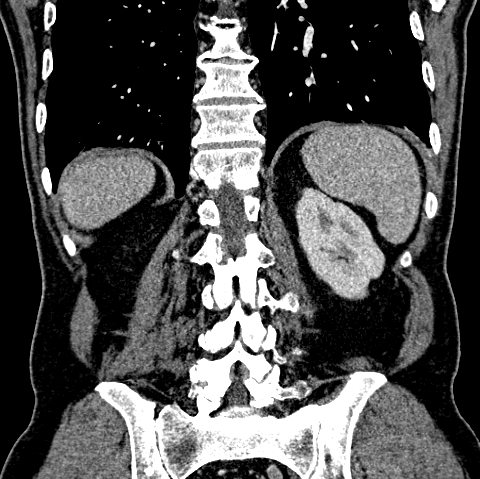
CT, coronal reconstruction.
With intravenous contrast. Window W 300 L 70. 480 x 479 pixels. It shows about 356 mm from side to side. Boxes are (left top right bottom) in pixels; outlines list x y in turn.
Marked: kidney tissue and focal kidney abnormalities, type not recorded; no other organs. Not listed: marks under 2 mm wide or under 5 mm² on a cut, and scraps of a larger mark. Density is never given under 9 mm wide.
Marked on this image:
No right kidney on this image. Left kidney tissue: outline (305 190 316 190 355 213 368 228 376 245 384 254 385 267 377 278 372 279 370 281 365 297 361 299 349 299 347 297 340 296 336 294 328 283 322 280 314 272 309 261 308 255 300 244 299 233 297 228 297 210 301 200 301 196).
The left kidney shows no marked focal lesion here.